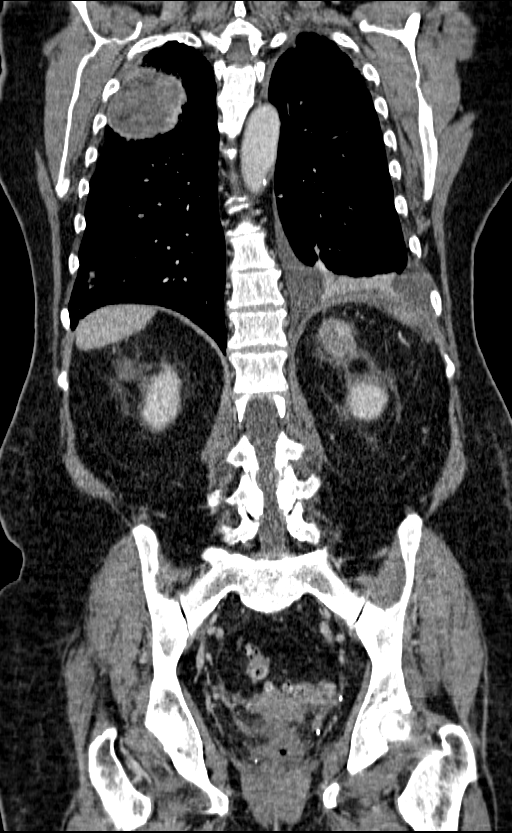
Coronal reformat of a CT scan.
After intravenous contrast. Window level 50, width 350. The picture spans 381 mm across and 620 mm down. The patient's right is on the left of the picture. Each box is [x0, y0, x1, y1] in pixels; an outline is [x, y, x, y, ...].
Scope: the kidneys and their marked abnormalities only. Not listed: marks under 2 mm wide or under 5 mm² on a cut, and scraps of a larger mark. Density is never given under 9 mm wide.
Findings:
The right renal parenchyma is at [143, 370, 181, 429]. The left renal parenchyma is at [346, 379, 389, 421].
[{"finding": "focal lesion", "kidney": "right", "site": "upper third", "size": "14 x 11 mm", "density": "attenuation near 30 HU", "notes": "on this cut it lies apart from the kidney tissue, which it reaches on other slices", "location": "[118, 360, 135, 380]"},
{"finding": "mass next to the left kidney", "size": "25 x 22 mm", "density": "about 65 HU inside", "notes": "more likely adrenal than renal", "location": "[320, 320, 354, 354]"}]